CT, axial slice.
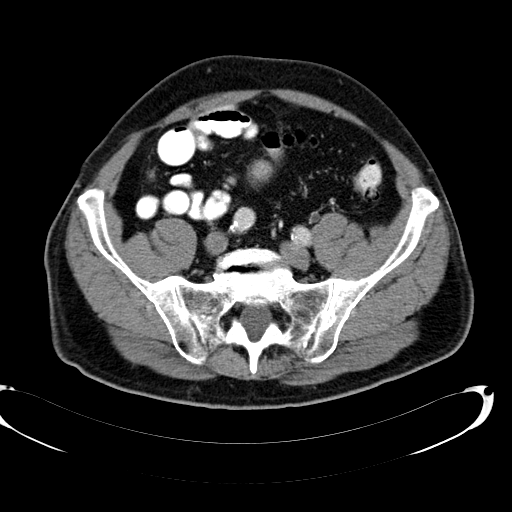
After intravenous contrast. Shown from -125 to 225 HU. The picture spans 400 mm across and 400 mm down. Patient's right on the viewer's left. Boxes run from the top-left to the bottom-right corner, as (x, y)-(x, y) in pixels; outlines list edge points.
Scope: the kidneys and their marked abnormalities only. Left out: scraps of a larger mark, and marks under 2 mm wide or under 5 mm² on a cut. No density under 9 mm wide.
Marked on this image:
This slice is roughly 8 cm below the level of the kidney and shows no kidney.